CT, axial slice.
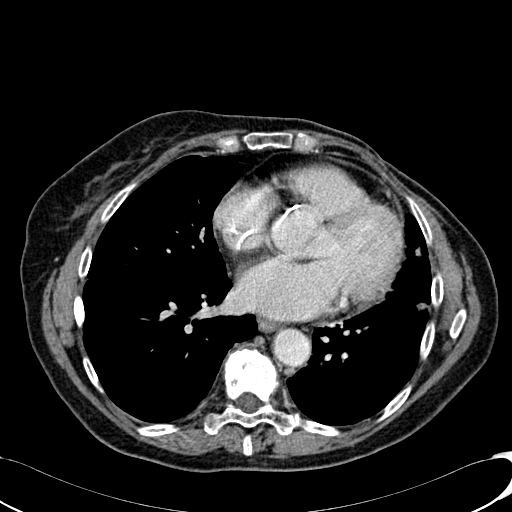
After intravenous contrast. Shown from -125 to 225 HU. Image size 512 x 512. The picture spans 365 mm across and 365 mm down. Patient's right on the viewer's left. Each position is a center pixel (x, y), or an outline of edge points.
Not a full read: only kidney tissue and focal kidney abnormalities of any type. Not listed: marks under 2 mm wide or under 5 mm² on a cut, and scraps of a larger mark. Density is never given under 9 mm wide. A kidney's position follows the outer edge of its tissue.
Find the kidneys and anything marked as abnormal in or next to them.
This slice is roughly 8 cm above the level of the kidneys and shows no kidney.